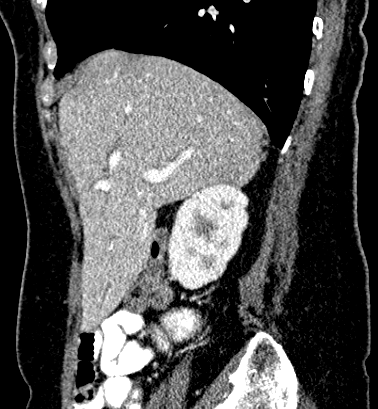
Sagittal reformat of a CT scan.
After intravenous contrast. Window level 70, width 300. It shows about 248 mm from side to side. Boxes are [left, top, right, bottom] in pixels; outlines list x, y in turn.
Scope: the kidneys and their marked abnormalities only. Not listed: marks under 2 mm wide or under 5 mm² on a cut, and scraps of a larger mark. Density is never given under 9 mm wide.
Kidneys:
Right kidney [165, 182, 251, 291].
The right kidney shows no marked focal abnormality here.